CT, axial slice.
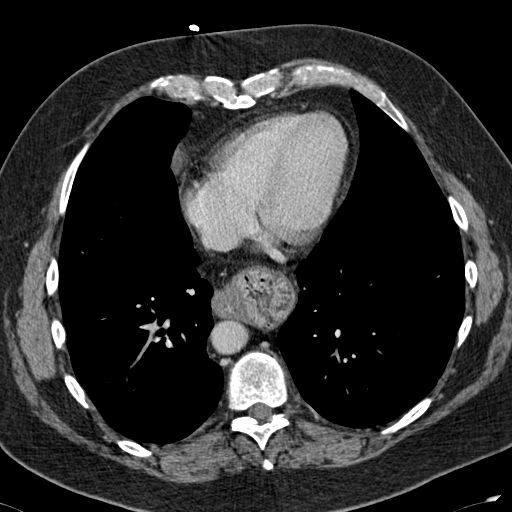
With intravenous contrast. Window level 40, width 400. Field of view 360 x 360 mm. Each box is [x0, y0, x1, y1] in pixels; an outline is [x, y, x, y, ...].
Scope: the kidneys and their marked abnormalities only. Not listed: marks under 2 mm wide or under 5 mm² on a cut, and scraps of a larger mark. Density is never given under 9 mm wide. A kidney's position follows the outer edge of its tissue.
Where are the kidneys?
The slice lies above the level of the kidneys, by about 9 cm; no kidney tissue is cut.
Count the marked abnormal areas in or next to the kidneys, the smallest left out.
None.